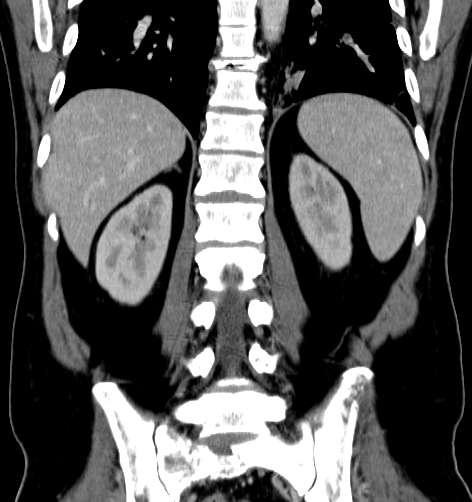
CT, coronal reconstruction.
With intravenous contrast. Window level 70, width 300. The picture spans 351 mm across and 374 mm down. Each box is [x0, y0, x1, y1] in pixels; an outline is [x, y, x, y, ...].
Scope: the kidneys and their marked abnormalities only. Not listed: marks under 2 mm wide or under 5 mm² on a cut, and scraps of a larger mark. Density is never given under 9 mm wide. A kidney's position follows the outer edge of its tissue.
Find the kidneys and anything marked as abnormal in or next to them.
Right kidney [93, 181, 174, 307]. Left kidney tissue: [287, 152, 354, 271].
No focal lesion is recorded in either kidney on this cut.